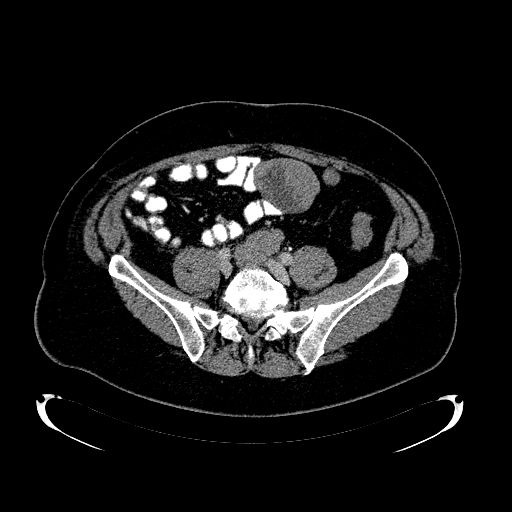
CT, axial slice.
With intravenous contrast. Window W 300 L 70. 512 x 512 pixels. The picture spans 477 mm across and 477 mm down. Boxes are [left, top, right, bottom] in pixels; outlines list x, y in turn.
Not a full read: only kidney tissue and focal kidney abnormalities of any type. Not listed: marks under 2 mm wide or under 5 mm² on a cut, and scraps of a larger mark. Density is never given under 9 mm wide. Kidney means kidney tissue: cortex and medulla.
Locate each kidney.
No kidney is on this slice, which lies roughly 8 cm below the level of the kidneys.
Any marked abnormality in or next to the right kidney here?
No.
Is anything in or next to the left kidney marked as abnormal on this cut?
No.